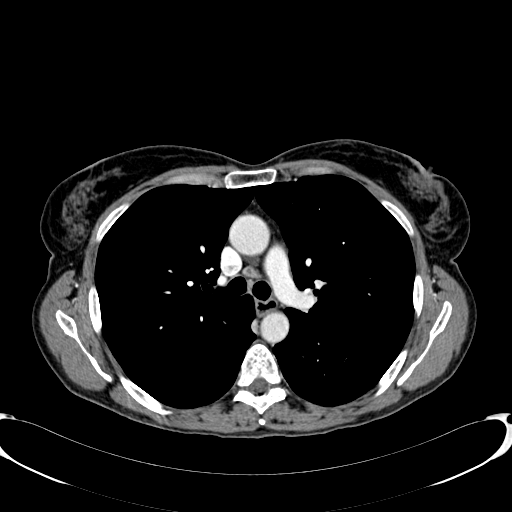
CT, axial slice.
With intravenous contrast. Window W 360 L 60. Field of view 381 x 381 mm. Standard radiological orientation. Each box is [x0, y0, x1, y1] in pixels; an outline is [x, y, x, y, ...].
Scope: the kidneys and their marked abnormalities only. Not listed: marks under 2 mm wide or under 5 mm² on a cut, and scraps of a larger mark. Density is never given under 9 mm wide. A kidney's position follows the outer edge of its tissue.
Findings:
No kidney is on this slice, which lies about 17 cm above the level of the kidneys.